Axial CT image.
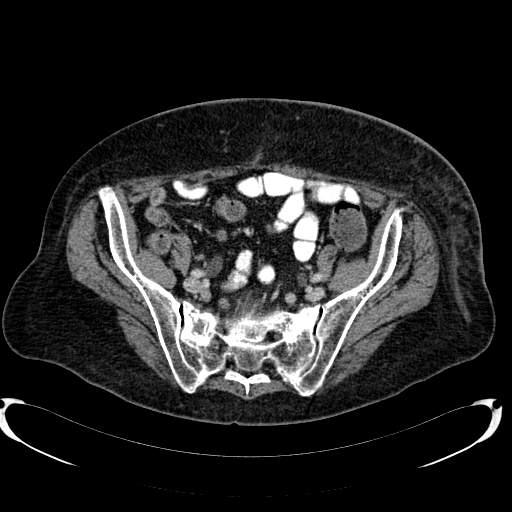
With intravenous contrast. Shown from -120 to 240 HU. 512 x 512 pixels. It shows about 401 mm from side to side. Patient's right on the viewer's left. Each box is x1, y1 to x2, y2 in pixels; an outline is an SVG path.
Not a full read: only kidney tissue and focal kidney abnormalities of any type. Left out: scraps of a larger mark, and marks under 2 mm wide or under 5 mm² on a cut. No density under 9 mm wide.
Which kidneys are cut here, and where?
The slice lies below the level of the kidneys, by roughly 7 cm; no kidney tissue is cut.
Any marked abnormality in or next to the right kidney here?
No.
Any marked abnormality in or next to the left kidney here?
No.